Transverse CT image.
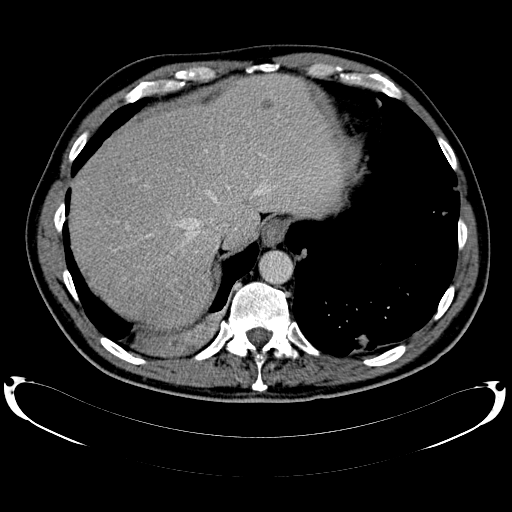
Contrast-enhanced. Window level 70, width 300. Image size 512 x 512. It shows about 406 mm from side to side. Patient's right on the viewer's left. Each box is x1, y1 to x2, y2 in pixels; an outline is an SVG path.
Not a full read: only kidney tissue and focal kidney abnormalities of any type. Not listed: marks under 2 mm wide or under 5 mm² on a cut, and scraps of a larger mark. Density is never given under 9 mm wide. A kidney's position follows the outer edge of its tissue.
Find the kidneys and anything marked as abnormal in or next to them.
This slice is about 4 cm above the level of the kidneys and shows no kidney.